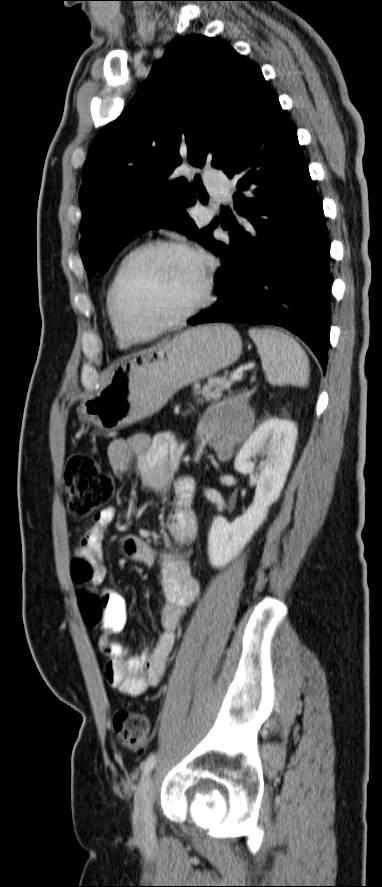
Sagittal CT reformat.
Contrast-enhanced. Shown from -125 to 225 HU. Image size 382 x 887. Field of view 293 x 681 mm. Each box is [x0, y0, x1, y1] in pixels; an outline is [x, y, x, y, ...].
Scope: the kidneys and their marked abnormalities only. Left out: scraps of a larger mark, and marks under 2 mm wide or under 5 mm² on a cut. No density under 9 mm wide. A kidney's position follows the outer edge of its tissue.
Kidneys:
Left kidney tissue: outline [273, 418, 287, 418, 292, 420, 297, 429, 293, 461, 285, 484, 276, 502, 270, 506, 264, 522, 252, 536, 250, 541, 230, 561, 218, 567, 212, 565, 209, 559, 208, 552, 209, 530, 214, 518, 217, 516, 222, 516, 226, 518, 229, 522, 232, 522, 251, 505, 255, 497, 255, 488, 251, 483, 250, 478, 247, 475, 243, 475, 235, 469, 236, 456, 240, 448, 243, 446, 243, 444, 246, 442, 252, 432, 261, 424, 263, 424, 266, 420, 271, 420].
The left kidney shows no marked abnormality here.